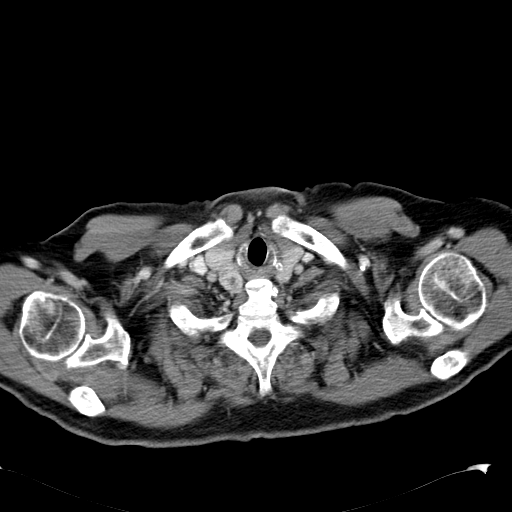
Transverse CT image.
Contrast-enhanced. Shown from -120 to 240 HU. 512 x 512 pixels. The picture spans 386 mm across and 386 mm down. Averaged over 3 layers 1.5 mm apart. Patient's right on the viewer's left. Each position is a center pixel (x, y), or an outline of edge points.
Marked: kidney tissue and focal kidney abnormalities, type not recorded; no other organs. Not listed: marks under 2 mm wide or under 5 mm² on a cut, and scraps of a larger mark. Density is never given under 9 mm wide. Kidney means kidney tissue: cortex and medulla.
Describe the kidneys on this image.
No kidney is on this slice, which lies roughly 31 cm above the level of the kidney.